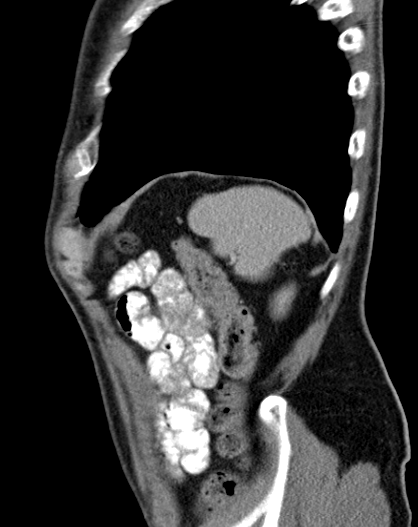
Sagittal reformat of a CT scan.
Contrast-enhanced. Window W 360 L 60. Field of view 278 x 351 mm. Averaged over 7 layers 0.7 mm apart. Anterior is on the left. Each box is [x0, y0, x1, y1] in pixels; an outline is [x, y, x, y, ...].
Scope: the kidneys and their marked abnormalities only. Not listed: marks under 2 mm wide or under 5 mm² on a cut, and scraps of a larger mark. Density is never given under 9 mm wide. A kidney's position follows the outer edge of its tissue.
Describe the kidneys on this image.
The left renal parenchyma is at [273, 286, 295, 316].
No focal abnormality is marked in the left kidney on this image.